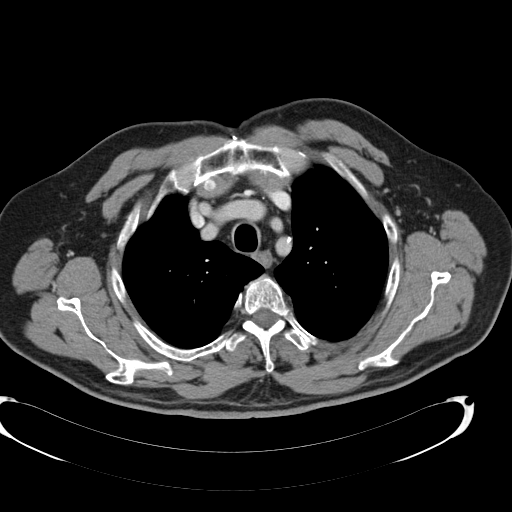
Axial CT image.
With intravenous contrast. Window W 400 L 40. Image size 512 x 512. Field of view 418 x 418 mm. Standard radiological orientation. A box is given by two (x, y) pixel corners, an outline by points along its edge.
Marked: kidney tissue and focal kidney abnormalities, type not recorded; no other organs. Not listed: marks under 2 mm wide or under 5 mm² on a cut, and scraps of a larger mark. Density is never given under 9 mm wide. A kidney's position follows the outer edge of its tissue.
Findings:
This slice is roughly 23 cm above the level of the kidneys and shows no kidney.